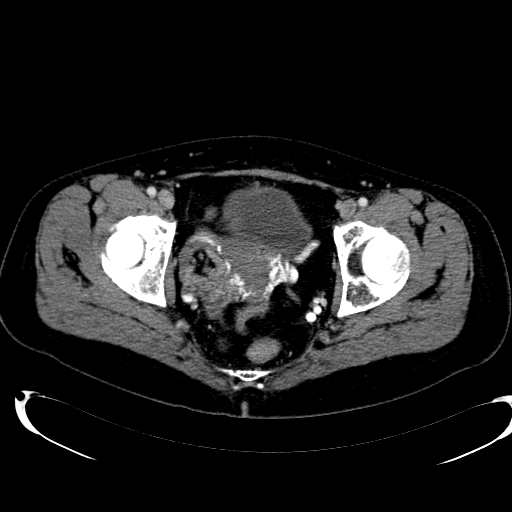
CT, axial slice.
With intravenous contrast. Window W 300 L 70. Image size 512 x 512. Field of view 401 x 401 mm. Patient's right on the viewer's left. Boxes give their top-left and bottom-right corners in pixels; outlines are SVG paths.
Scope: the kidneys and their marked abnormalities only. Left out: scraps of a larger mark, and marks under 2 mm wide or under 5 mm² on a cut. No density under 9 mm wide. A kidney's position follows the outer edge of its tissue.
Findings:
The slice lies below the level of the kidneys, by about 12 cm; no kidney tissue is cut.